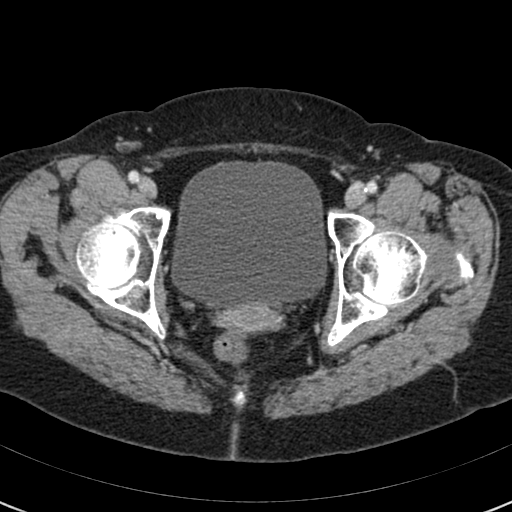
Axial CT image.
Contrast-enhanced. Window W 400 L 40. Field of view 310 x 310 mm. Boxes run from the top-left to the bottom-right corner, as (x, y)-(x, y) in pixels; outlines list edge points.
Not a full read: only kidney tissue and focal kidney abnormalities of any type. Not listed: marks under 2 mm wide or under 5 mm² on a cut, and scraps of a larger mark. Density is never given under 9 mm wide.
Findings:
No kidney is on this slice, which lies roughly 20 cm below the level of the kidneys.